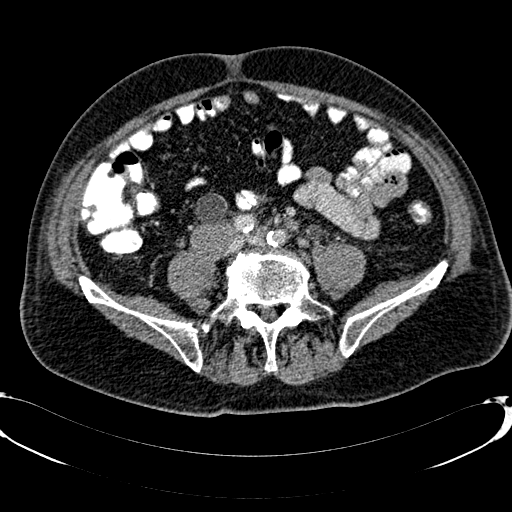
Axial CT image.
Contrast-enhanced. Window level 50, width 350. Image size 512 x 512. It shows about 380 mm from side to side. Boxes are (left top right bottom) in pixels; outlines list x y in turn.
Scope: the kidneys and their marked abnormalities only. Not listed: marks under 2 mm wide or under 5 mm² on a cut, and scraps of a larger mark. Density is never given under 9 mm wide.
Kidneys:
This slice is about 4 cm below the level of the kidneys and shows no kidney.